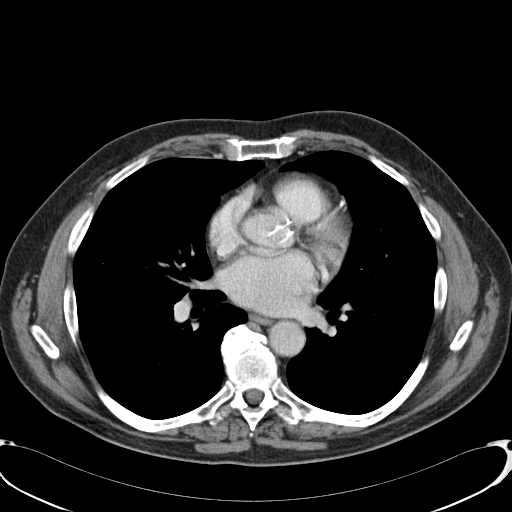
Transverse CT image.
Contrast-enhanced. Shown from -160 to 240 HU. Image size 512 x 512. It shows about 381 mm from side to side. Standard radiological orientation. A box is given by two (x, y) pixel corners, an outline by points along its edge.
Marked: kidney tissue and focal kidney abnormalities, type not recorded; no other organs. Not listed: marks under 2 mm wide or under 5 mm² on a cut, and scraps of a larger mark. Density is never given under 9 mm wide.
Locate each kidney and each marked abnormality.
The slice lies above the level of the kidneys, by about 15 cm; no kidney tissue is cut.